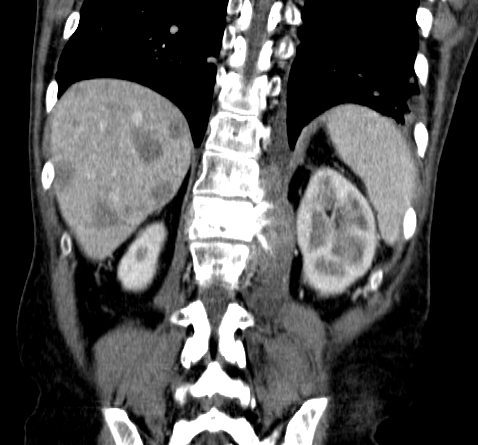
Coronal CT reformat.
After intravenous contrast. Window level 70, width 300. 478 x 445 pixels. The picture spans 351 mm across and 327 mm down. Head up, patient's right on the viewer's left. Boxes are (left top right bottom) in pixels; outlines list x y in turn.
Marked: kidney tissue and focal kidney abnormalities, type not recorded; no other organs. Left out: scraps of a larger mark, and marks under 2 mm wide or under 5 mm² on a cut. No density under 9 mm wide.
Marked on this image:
Right kidney tissue: outline (154 224 160 224 164 227 162 233 164 239 162 241 158 257 156 259 156 266 151 275 150 282 139 290 129 290 124 286 119 279 119 268 121 262 134 241 140 234 148 227). Left kidney tissue: outline (322 167 332 168 358 188 366 198 369 206 374 213 373 219 375 224 375 247 373 250 374 253 369 268 348 286 332 292 328 290 319 290 311 284 305 271 304 257 299 246 298 240 298 221 300 217 300 208 305 198 305 195 310 184 310 180 313 178 317 170).
No focal abnormality is marked in either kidney on this image.